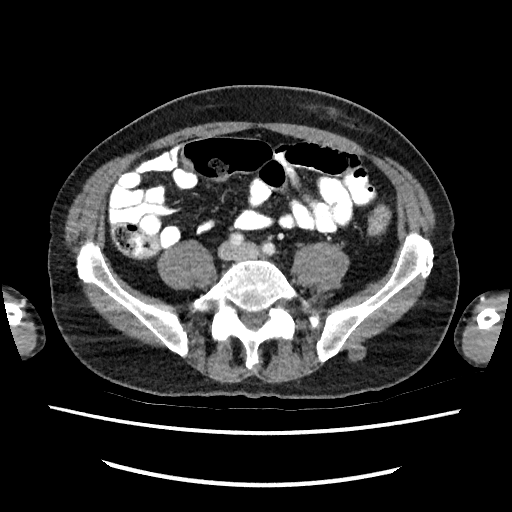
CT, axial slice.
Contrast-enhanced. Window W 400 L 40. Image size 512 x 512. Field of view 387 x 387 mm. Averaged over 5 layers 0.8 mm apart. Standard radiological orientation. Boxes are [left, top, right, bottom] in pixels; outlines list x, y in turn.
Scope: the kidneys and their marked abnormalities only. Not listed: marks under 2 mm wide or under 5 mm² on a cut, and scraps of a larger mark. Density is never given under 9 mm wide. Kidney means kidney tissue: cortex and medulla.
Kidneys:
The slice lies below the level of the kidney, by about 6 cm; no kidney tissue is cut.